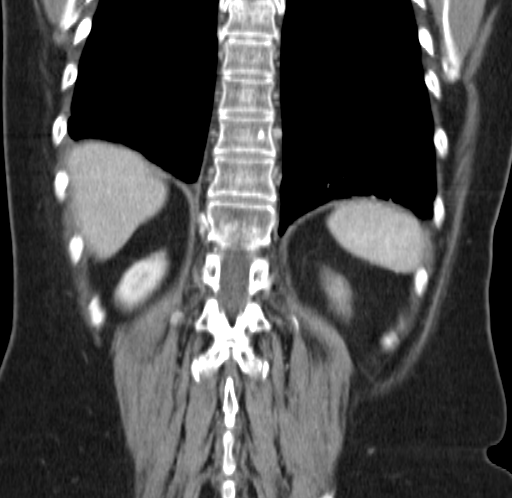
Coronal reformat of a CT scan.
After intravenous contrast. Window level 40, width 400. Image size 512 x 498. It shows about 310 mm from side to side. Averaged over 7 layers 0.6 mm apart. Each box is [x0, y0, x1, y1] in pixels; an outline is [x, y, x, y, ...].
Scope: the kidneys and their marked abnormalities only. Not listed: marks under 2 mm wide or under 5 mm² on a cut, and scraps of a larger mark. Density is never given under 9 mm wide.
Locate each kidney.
The right renal parenchyma is at [117, 254, 166, 307]. Left kidney [329, 278, 349, 308].
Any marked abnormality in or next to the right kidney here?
No. No focal abnormality is marked in the right kidney on this image.
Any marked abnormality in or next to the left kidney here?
No. No focal lesion is recorded in the left kidney on this cut.